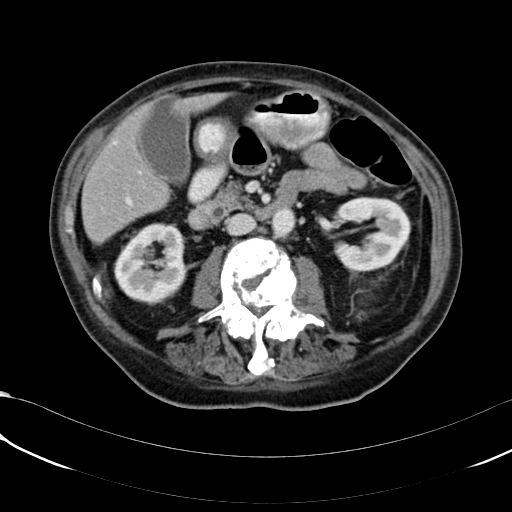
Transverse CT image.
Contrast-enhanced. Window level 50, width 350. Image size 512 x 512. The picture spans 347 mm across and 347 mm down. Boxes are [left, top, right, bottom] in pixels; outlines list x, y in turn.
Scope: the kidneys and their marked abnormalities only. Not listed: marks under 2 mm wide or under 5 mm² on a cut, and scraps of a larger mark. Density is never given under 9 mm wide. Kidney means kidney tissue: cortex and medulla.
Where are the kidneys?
Right kidney [113, 222, 188, 306]. Left kidney tissue: [333, 196, 412, 273].
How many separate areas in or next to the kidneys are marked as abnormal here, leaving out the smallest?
None to list on this cut.
No abnormality is recorded in the right kidney on this cut.